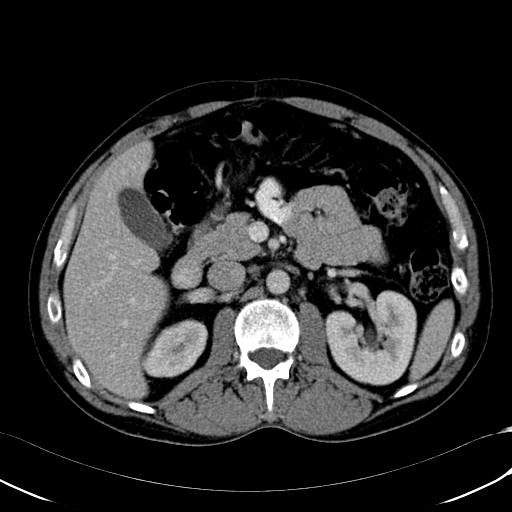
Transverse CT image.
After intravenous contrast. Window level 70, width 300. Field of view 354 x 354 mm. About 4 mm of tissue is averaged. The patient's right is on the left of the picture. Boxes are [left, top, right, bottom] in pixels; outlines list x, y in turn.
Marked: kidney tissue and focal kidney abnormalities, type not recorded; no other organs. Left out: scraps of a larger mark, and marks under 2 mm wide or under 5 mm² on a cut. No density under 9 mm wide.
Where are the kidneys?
The right renal parenchyma is at [144, 318, 209, 379], cut through its upper third. Left kidney [323, 290, 418, 387].
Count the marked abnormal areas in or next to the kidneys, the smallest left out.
None.
No focal abnormality is marked in either kidney on this image.